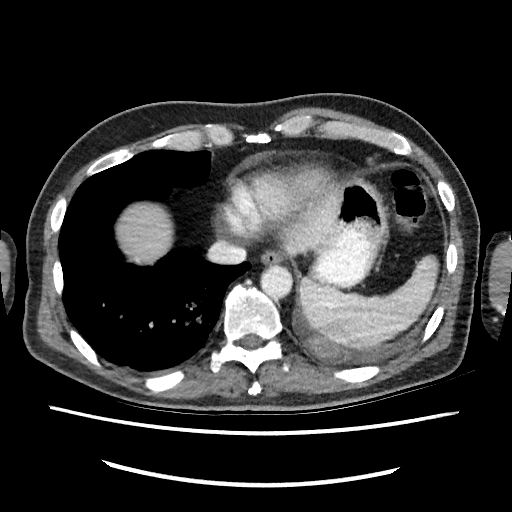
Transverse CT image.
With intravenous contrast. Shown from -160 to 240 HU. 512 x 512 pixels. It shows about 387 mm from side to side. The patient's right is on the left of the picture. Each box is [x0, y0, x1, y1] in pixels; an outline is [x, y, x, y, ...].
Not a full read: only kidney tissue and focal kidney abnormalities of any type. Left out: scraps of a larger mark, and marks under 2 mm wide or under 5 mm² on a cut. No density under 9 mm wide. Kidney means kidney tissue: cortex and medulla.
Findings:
The slice lies above the level of the kidney, by about 6 cm; no kidney tissue is cut.